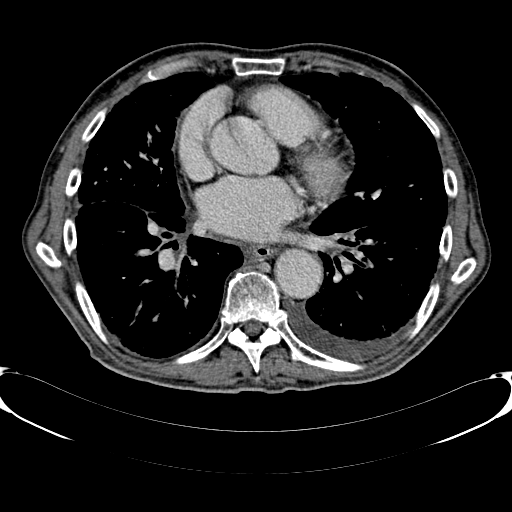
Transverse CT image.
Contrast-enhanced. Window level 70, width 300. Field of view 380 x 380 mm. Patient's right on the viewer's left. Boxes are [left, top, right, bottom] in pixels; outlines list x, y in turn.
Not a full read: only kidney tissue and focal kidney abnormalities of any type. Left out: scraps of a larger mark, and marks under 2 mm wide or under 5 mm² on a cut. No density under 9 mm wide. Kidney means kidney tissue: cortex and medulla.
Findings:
No kidney is on this slice, which lies roughly 10 cm above the level of the kidneys.